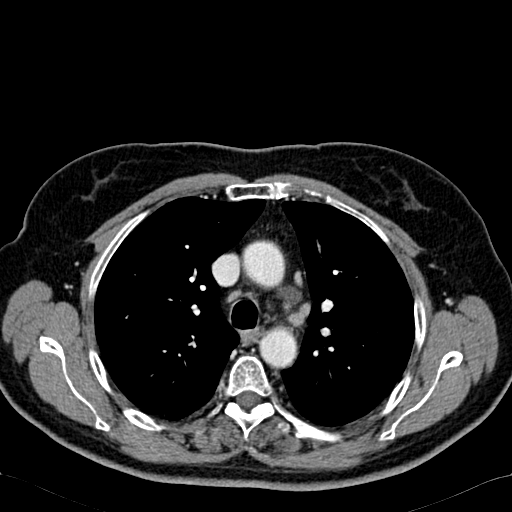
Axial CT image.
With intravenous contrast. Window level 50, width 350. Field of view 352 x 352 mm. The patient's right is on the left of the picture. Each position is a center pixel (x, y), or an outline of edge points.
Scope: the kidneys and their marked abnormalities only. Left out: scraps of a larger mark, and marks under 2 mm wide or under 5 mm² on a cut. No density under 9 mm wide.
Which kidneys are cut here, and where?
No kidney is on this slice, which lies about 18 cm above the level of the kidney.
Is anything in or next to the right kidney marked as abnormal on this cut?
No.
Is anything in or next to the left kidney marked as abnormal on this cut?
No.